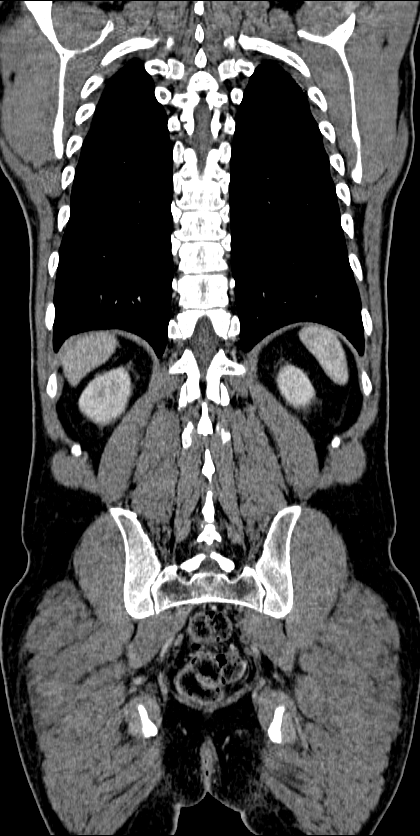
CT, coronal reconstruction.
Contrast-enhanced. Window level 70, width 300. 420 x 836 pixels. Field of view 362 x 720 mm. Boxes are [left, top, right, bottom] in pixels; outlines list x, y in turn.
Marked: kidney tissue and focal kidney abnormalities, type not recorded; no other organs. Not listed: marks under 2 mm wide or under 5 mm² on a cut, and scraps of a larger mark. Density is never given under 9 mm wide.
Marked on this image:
Right kidney tissue: [77, 365, 133, 425]. The left renal parenchyma is at [274, 362, 318, 411].
No focal lesion is recorded in either kidney on this cut.